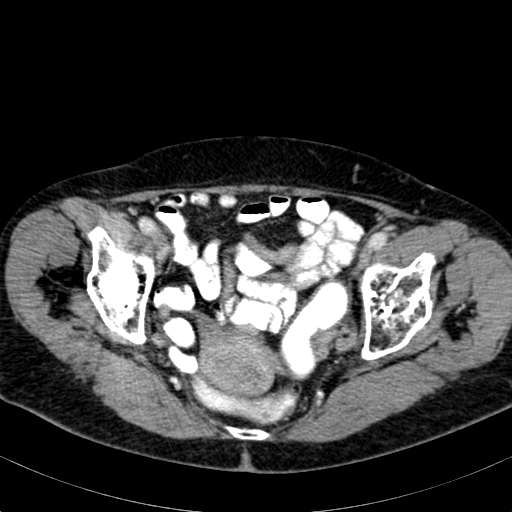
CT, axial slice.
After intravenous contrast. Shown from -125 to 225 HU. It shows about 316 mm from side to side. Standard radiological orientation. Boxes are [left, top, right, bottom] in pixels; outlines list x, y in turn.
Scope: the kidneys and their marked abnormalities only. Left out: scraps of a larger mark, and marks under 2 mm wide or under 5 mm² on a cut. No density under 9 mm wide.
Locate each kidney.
No kidney is on this slice, which lies roughly 15 cm below the level of the kidneys.
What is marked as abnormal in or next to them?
None.